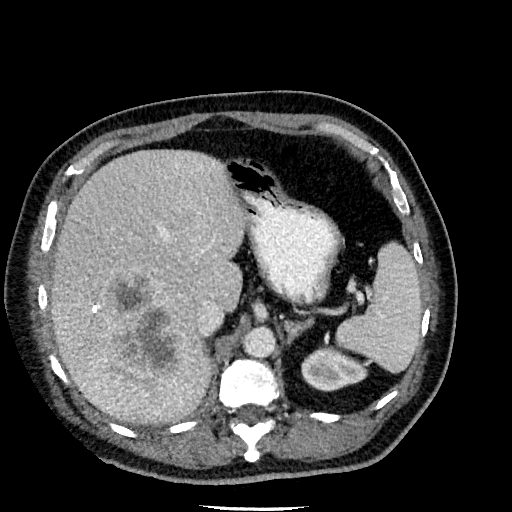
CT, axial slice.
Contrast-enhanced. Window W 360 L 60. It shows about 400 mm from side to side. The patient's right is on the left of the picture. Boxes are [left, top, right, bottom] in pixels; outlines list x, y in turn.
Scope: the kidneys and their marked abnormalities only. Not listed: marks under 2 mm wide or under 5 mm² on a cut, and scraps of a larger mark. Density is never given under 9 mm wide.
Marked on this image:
The right kidney is not seen on this cut. Left kidney tissue: [301, 348, 367, 393], cut through its upper third.
The left kidney shows no marked focal abnormality here.